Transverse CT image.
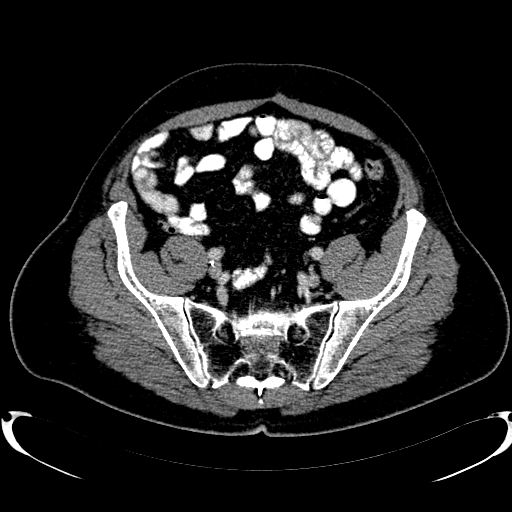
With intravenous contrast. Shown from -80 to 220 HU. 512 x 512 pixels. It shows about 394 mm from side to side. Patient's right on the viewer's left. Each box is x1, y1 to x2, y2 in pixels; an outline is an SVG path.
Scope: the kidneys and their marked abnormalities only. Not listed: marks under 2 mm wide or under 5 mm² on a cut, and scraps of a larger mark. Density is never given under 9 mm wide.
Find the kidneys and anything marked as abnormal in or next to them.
The slice lies below the level of the kidneys, by roughly 9 cm; no kidney tissue is cut.